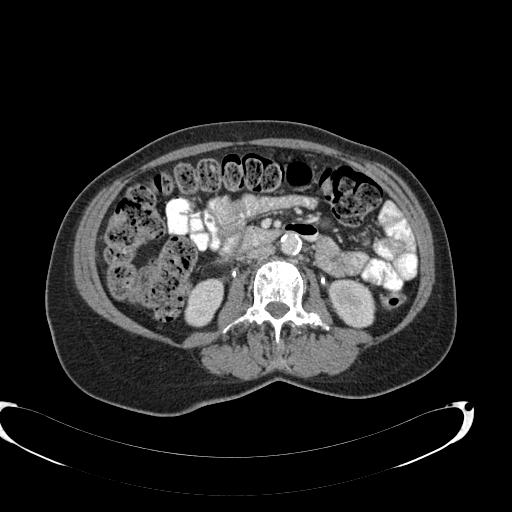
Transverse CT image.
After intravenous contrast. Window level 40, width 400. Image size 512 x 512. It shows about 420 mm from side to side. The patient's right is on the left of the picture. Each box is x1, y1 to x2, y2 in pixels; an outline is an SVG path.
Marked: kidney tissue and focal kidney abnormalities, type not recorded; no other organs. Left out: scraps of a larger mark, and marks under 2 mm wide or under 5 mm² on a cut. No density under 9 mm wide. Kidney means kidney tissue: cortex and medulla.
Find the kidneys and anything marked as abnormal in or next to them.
Right kidney x1=183 y1=277 x2=225 y2=329, at the level of its lower pole. The left renal parenchyma is at x1=327 y1=278 x2=377 y2=331, cut through its lower pole.
No focal abnormality is marked in either kidney on this image.